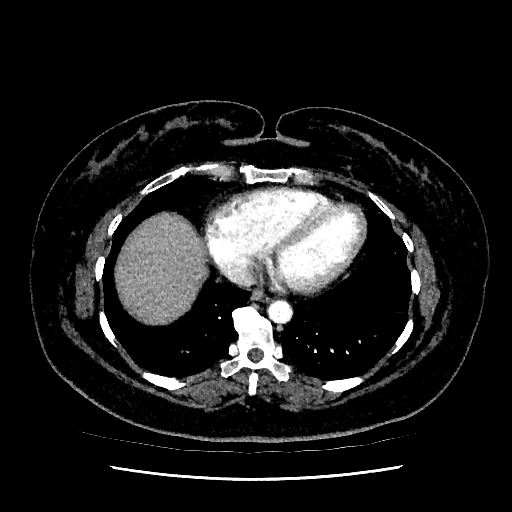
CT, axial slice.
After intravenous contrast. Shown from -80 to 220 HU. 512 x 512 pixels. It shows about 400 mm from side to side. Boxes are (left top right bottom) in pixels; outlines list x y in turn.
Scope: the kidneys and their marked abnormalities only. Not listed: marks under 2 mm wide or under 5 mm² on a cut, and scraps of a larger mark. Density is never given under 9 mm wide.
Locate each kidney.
This slice is roughly 7 cm above the level of the kidneys and shows no kidney.
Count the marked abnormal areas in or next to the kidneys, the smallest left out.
None.